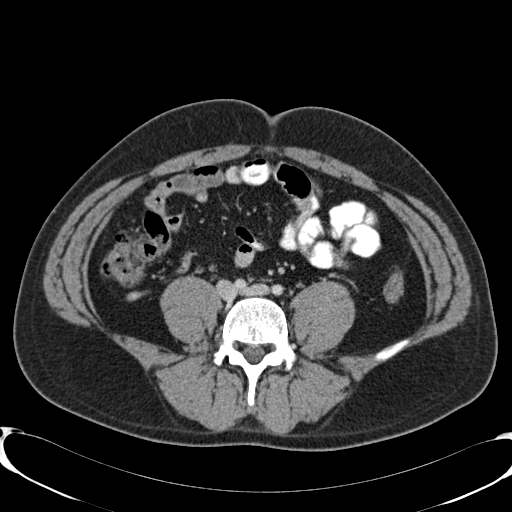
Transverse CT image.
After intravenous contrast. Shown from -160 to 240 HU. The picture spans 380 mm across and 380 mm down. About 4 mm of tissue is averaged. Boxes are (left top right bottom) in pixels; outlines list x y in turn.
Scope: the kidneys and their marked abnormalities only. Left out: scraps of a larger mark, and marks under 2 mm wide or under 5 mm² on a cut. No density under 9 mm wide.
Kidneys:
The slice lies below the level of the kidneys, by roughly 7 cm; no kidney tissue is cut.